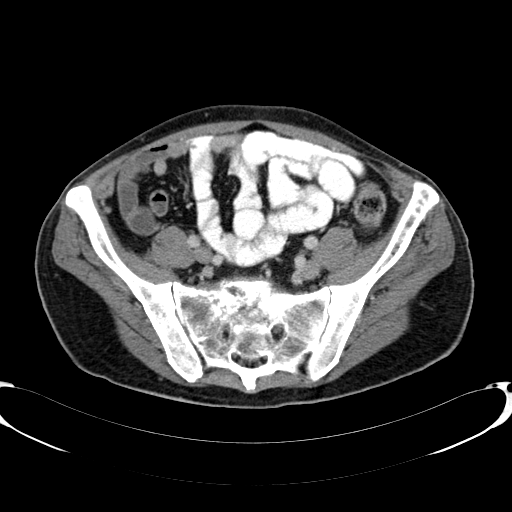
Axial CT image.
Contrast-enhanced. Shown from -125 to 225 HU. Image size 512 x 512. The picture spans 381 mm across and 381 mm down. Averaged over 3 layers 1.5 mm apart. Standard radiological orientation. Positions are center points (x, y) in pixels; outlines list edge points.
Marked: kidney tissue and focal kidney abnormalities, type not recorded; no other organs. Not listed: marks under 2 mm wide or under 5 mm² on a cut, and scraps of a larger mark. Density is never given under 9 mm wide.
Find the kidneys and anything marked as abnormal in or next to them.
This slice is roughly 10 cm below the level of the kidneys and shows no kidney.